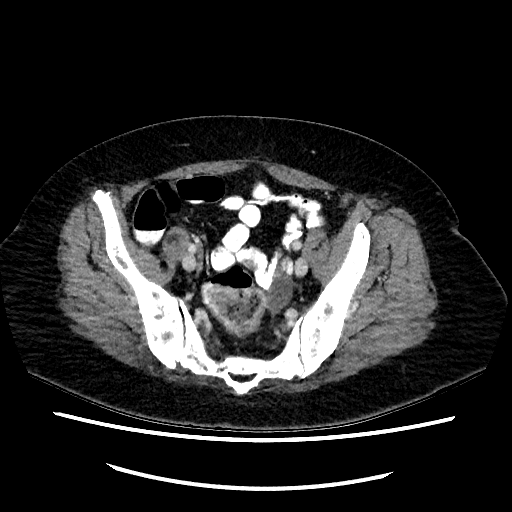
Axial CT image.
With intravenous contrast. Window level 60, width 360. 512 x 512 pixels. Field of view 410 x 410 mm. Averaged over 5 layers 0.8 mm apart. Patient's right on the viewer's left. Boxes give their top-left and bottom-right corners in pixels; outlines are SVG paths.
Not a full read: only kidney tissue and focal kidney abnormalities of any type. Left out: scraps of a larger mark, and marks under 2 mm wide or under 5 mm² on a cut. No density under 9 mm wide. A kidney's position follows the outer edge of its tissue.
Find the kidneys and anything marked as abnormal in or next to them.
This slice is about 6 cm below the level of the kidneys and shows no kidney.